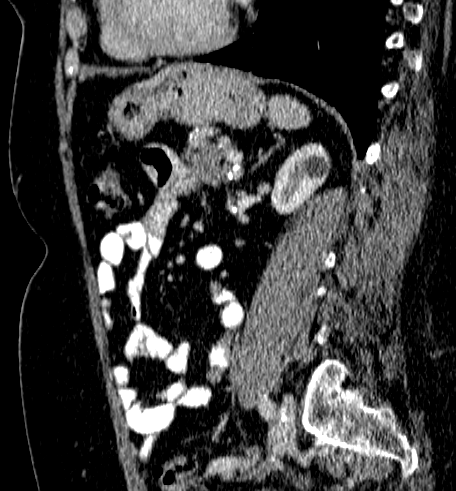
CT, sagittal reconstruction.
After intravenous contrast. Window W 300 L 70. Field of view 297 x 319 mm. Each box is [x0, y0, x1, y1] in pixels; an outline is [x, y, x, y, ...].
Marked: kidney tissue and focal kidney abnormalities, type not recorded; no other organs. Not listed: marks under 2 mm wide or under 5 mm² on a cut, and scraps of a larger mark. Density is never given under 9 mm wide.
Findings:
Left kidney tissue: outline [311, 143, 321, 146, 327, 155, 327, 160, 316, 155, 310, 155, 303, 163, 306, 168, 304, 170, 312, 180, 324, 176, 324, 182, 316, 189, 316, 191, 311, 193, 302, 205, 300, 205, 295, 210, 292, 210, 287, 214, 281, 214, 271, 205, 271, 192, 275, 185, 276, 176, 279, 172, 279, 169, 282, 167, 285, 160, 290, 155, 303, 145, 309, 145].
The left kidney has a focal abnormality of 17 x 16 mm, posterior part, at [302, 154, 330, 181]; mean about 15 HU, hypodense to the adjacent parenchyma (125 HU).